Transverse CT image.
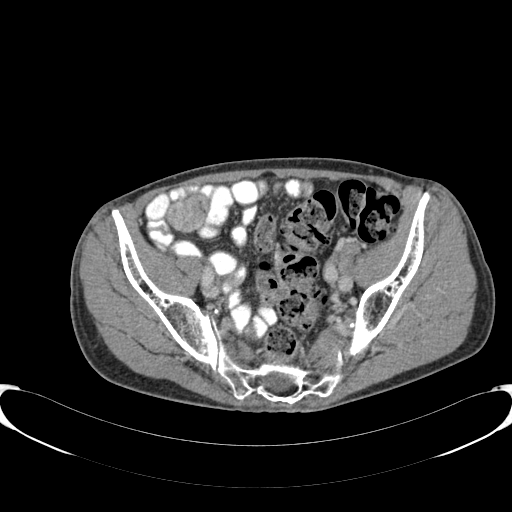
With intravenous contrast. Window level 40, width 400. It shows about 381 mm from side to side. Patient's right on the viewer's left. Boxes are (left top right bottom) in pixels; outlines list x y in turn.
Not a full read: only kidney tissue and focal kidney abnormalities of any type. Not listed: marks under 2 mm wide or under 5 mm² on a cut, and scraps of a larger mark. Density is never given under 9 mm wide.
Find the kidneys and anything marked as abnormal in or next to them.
The slice lies below the level of the kidneys, by roughly 7 cm; no kidney tissue is cut.